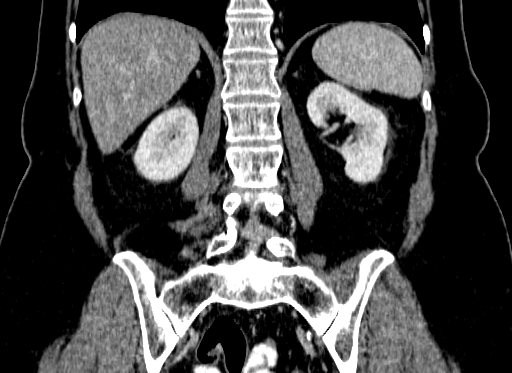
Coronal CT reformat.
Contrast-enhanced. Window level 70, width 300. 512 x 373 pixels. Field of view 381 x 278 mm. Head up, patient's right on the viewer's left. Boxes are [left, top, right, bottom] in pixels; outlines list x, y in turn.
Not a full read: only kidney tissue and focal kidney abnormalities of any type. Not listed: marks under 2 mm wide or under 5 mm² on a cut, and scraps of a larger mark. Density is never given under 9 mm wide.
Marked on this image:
Right kidney tissue: outline [176, 103, 185, 103, 189, 107, 189, 109, 194, 113, 197, 119, 199, 129, 198, 143, 195, 148, 194, 155, 188, 164, 188, 167, 176, 179, 157, 183, 151, 179, 148, 179, 138, 171, 134, 163, 134, 156, 136, 154, 140, 139, 149, 125, 163, 111, 165, 111, 168, 107, 171, 107]. Left kidney tissue: outline [320, 83, 337, 83, 342, 87, 345, 87, 361, 99, 363, 99, 366, 103, 382, 111, 386, 116, 388, 131, 383, 154, 383, 167, 378, 179, 372, 183, 357, 183, 353, 179, 351, 179, 345, 171, 345, 160, 341, 149, 351, 141, 357, 135, 358, 132, 358, 130, 354, 127, 351, 120, 340, 111, 332, 111, 328, 114, 326, 125, 323, 127, 318, 127, 315, 125, 309, 116, 307, 112, 307, 101, 309, 95].
No focal abnormality is marked in either kidney on this image.